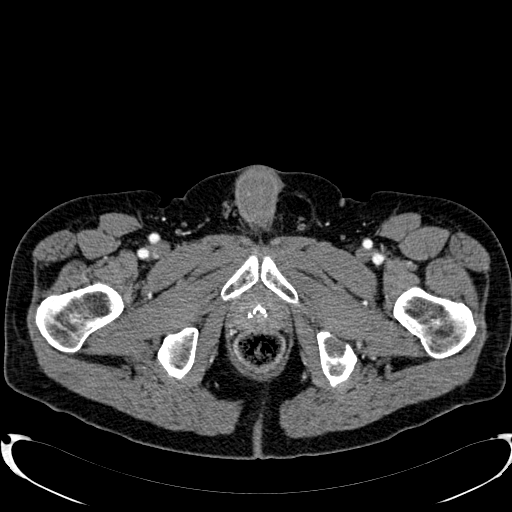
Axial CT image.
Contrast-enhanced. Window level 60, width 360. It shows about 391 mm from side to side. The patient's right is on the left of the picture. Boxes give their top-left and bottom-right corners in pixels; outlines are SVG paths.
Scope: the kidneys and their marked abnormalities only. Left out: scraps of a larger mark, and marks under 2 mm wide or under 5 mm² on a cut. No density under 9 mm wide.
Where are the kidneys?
This slice is about 20 cm below the level of the kidney and shows no kidney.
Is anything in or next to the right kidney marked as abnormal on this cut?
No.
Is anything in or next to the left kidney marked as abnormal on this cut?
No.